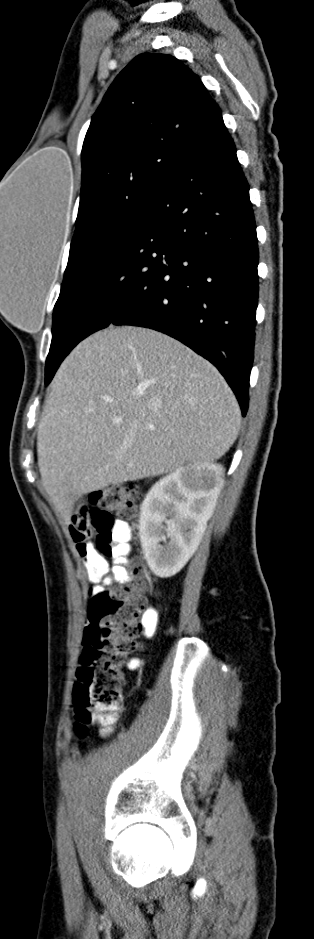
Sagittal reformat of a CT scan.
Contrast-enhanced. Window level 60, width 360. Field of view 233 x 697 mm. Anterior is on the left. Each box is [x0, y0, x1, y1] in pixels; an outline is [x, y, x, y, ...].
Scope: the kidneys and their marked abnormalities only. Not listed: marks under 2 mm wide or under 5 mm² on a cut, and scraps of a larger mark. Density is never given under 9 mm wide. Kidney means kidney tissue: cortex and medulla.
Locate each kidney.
Right kidney [137, 459, 227, 580].
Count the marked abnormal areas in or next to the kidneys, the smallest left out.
One.
1.8 x 1.3 cm lesion of the right kidney, outline [189, 466, 193, 468, 197, 467, 199, 469, 198, 489, 197, 490, 190, 490, 184, 484, 182, 470, 186, 469]; average density 75 HU, hypodense to the adjacent parenchyma (120 HU).